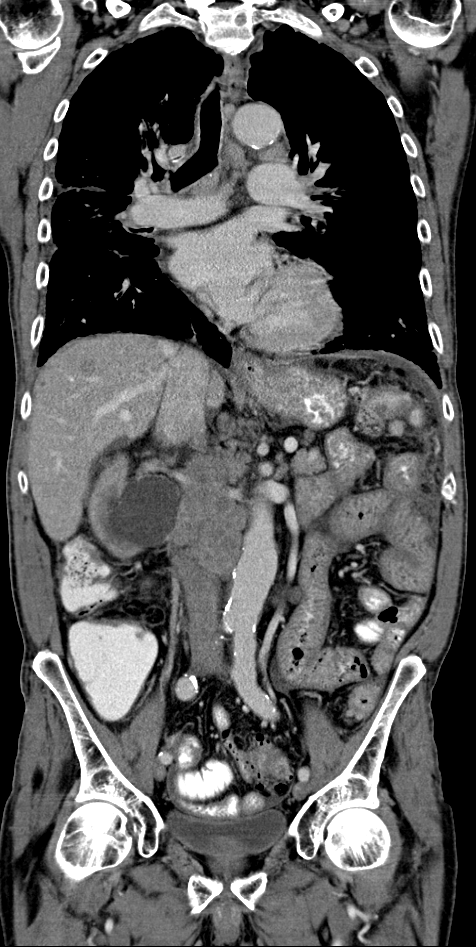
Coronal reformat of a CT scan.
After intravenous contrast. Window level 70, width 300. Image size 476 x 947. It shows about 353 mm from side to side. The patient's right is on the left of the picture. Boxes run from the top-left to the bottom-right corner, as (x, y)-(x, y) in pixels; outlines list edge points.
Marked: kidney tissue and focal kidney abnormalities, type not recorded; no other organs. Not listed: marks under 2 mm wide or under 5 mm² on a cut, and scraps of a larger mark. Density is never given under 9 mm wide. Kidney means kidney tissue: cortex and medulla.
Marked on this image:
Right kidney tissue: outline (117, 456) (125, 457) (127, 464) (127, 475) (124, 490) (120, 498) (115, 502) (113, 506) (113, 522) (116, 531) (124, 537) (125, 542) (130, 547) (140, 550) (128, 559) (120, 559) (115, 557) (95, 536) (89, 522) (89, 501) (93, 488) (106, 465) (114, 457). The left kidney is not seen on this cut.
No abnormality is recorded in the right kidney on this cut.